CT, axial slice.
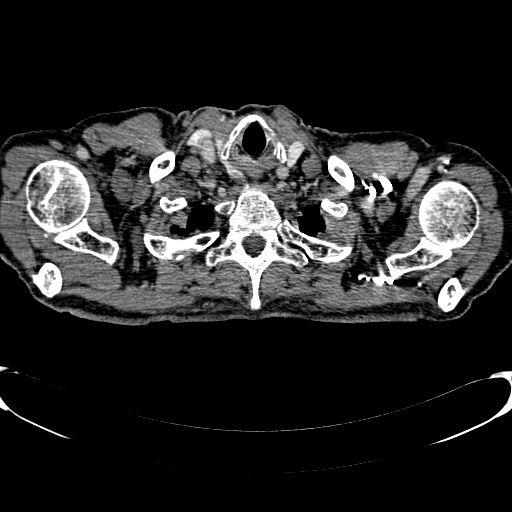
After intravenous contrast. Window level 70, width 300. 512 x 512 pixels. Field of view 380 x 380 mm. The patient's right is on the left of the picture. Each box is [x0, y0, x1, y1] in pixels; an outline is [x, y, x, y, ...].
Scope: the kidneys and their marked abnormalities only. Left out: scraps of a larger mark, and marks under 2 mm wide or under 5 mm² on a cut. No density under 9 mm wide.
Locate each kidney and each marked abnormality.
No kidney is on this slice, which lies roughly 27 cm above the level of the kidneys.